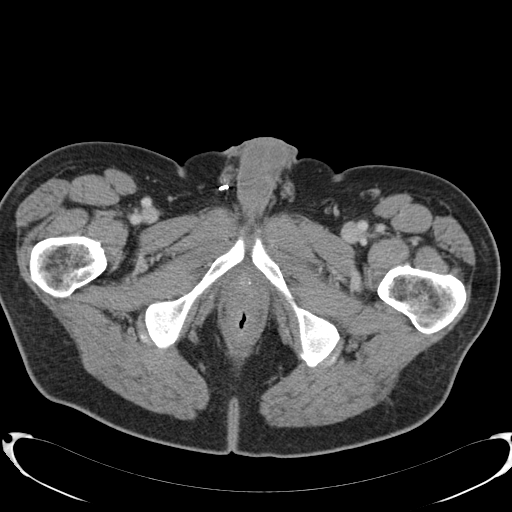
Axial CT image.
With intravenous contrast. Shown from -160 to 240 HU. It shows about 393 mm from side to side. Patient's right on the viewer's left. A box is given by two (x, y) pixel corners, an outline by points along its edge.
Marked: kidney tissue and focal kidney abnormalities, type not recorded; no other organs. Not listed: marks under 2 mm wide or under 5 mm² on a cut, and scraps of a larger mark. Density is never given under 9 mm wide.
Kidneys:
No kidney is on this slice, which lies roughly 21 cm below the level of the kidneys.